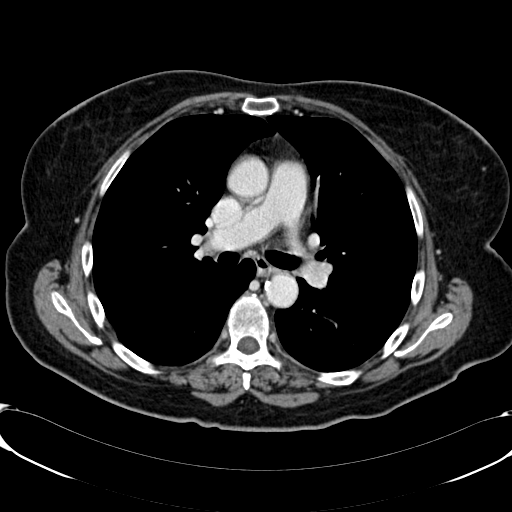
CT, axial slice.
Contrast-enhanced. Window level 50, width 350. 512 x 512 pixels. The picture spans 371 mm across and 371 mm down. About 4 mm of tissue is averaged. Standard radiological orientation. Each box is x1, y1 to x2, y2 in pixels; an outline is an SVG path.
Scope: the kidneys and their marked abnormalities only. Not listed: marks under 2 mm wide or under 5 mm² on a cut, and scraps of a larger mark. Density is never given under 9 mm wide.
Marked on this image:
This slice is about 12 cm above the level of the kidneys and shows no kidney.